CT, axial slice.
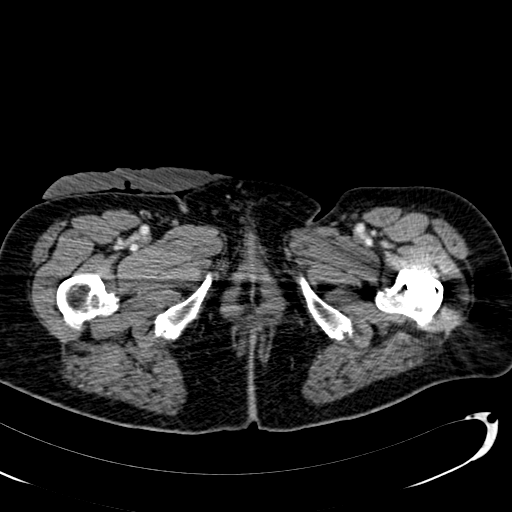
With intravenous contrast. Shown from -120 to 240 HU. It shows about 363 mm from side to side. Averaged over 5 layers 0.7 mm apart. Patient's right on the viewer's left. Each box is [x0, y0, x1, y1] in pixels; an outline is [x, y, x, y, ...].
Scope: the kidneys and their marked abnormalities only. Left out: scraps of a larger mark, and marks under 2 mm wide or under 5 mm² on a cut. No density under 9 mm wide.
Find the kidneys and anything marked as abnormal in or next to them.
No kidney is on this slice, which lies roughly 19 cm below the level of the kidneys.